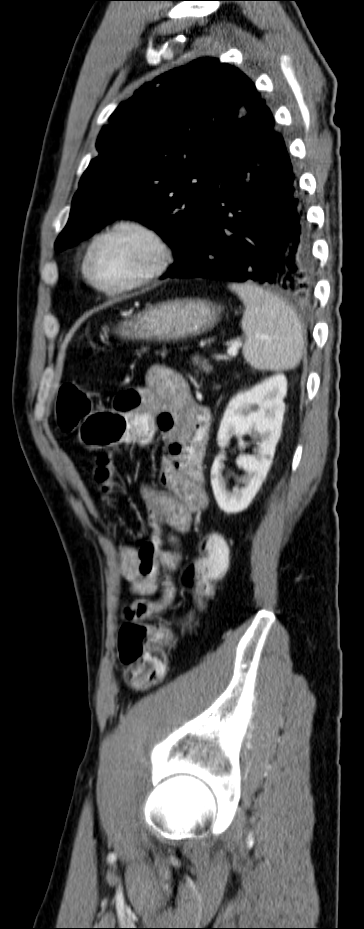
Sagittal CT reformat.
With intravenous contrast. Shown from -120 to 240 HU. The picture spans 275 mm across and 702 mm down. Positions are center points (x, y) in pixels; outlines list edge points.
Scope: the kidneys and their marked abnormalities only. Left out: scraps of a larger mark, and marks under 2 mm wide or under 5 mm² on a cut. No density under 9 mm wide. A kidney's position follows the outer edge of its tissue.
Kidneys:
Left kidney tissue: outline (278, 374) (283, 374) (287, 380) (287, 393) (284, 400) (286, 410) (284, 413) (282, 434) (280, 436) (279, 441) (276, 444) (274, 458) (272, 460) (270, 470) (267, 473) (267, 476) (262, 483) (262, 486) (249, 506) (238, 514) (226, 514) (218, 506) (216, 498) (214, 496) (213, 487) (211, 484) (211, 479) (214, 477) (214, 476) (211, 474) (213, 463) (215, 460) (222, 464) (222, 475) (225, 479) (227, 489) (236, 490) (243, 484) (243, 481) (245, 479) (243, 476) (244, 472) (238, 466) (238, 461) (242, 455) (250, 454) (253, 451) (256, 445) (256, 440) (254, 436) (250, 434) (234, 435) (225, 449) (221, 449) (218, 445) (218, 431) (220, 428) (223, 415) (230, 400) (239, 392) (245, 391) (263, 380) (267, 379) (270, 376).
- Focal lesion of the left kidney, at center (213, 476); under 5 mm on this cut.
- Focal lesion of the left kidney, at center (267, 457); under 5 mm on this cut.